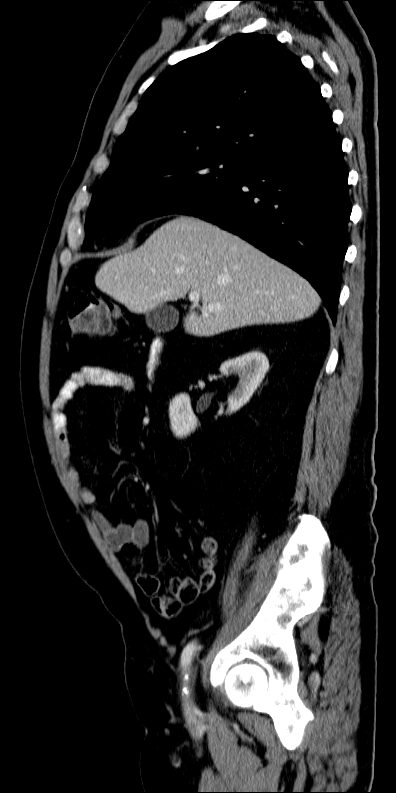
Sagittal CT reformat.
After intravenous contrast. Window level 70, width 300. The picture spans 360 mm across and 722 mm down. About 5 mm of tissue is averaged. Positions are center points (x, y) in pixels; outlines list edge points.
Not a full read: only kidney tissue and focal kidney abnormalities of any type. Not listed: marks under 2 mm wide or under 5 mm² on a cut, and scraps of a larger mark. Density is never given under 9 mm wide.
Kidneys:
Right kidney tissue: in two parts, outline (180, 393) (189, 394) (192, 410) (198, 416) (197, 418) (199, 421) (196, 430) (186, 437) (177, 437) (172, 432) (169, 419) (170, 403) (173, 398) and outline (250, 351) (260, 351) (266, 354) (269, 360) (268, 372) (264, 380) (252, 395) (247, 404) (233, 413) (226, 412) (228, 406) (229, 394) (237, 389) (236, 388) (239, 386) (237, 381) (242, 377) (239, 376) (237, 373) (232, 373) (229, 376) (223, 375) (220, 373) (220, 367) (224, 361) (228, 359) (233, 359) (237, 356) (240, 356) (244, 353) (248, 353).
Right renal focal abnormality, at center (263, 385); only its edge is cut here.